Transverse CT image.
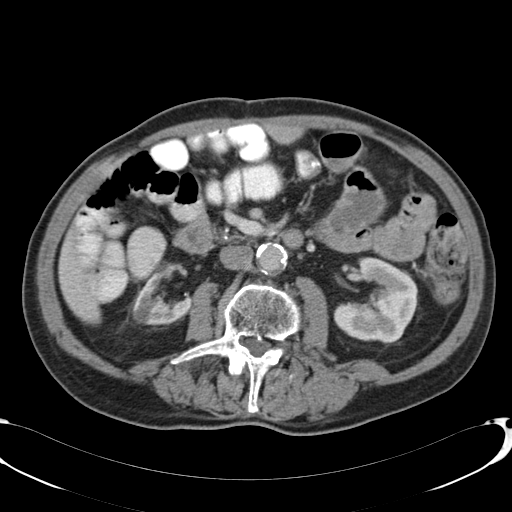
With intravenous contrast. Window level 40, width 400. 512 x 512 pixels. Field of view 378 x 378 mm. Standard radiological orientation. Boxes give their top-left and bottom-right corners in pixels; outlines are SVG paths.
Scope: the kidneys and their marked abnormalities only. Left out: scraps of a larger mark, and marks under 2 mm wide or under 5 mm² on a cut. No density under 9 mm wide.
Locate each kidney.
Right kidney tissue: outline M170 264H178L181 266V270H175L172 272V271L170 275L166 278L156 293L157 298L167 307L175 306L186 298L191 299V305L187 313L181 318L165 324L152 325L148 323L151 318L150 312L146 308H140L134 310L135 302L152 275L154 273L165 274L168 271Z, cut through its mid portion. Left kidney tissue: x1=333 y1=257 x2=420 y2=345, at the level of its mid portion.
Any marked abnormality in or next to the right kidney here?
Yes. 14 mm focal lesion of the right kidney, posterolateral part, at x1=132 y1=307 x2=152 y2=326; about 15 HU inside, close to water in density. The right kidney has a focal lesion of 13 mm, anterior part, at x1=153 y1=259 x2=170 y2=275; average density 5 HU, lower than the kidney tissue beside it (about 55 HU).
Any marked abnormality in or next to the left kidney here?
No. The left kidney shows no marked focal lesion here.